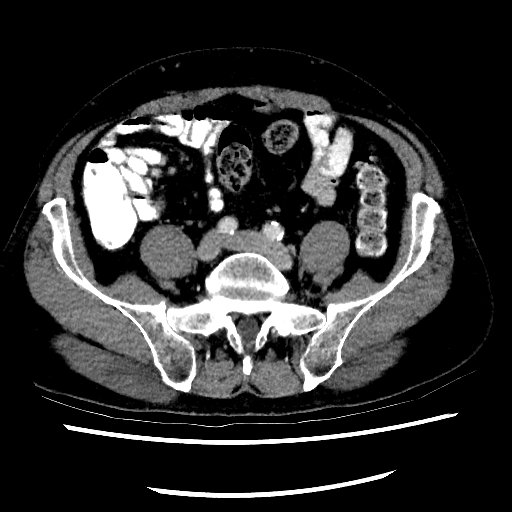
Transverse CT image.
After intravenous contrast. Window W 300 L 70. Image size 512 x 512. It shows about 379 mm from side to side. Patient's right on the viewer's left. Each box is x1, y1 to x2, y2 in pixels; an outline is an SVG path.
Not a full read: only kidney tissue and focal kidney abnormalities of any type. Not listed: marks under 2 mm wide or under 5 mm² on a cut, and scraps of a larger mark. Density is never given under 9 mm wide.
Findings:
The slice lies below the level of the kidneys, by about 8 cm; no kidney tissue is cut.